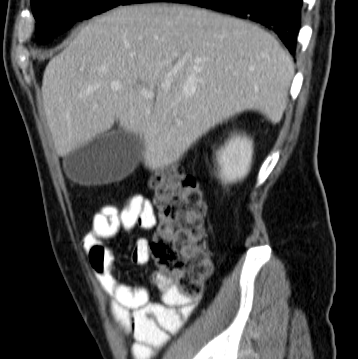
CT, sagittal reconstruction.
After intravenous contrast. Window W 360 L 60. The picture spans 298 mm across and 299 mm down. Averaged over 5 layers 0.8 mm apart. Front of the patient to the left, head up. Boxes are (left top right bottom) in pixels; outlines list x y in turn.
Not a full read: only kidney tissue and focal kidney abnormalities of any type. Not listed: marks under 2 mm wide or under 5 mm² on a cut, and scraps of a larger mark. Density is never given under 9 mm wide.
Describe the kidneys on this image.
Right kidney tissue: (214 133 255 186).
No focal abnormality is marked in the right kidney on this image.